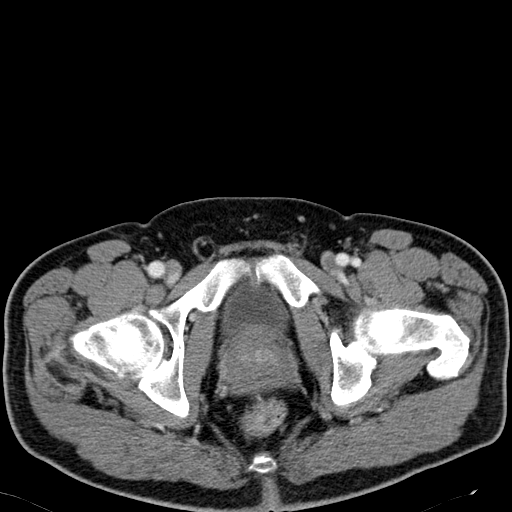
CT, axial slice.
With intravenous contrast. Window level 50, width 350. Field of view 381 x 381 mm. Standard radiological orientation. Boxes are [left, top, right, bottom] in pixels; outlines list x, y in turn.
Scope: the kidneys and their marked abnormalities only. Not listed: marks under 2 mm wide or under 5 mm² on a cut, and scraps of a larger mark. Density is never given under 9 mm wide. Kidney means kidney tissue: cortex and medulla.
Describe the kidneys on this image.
The slice lies below the level of the kidneys, by roughly 21 cm; no kidney tissue is cut.